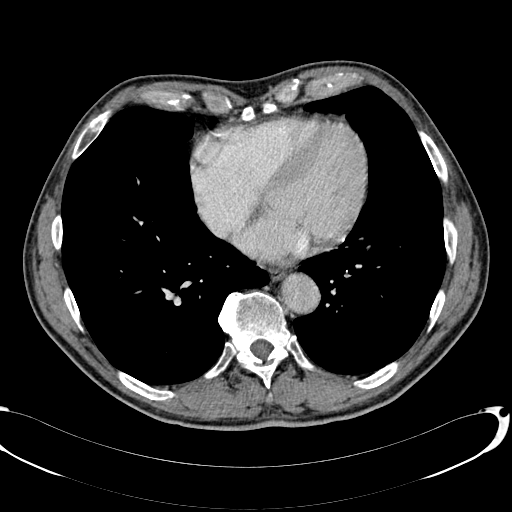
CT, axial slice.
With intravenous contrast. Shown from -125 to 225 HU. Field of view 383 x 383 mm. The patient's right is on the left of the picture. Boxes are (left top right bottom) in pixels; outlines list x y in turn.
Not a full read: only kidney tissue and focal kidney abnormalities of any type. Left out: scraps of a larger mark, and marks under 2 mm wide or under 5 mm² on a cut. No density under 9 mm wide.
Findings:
The slice lies above the level of the kidneys, by about 9 cm; no kidney tissue is cut.